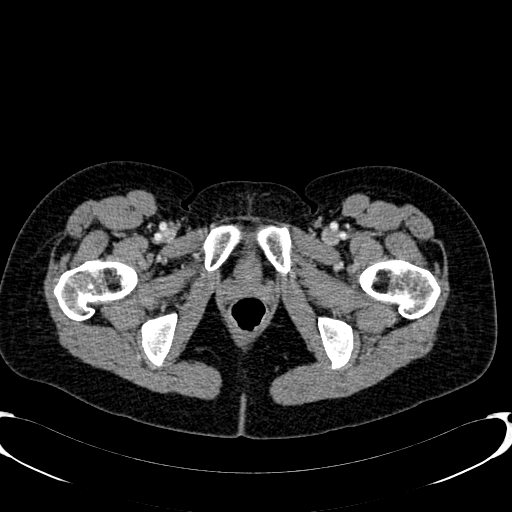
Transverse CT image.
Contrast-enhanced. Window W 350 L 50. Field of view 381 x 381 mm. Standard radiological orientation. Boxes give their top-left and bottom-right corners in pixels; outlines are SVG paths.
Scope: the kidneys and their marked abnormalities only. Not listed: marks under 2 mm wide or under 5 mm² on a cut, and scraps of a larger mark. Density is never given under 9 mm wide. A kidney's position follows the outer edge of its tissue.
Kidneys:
This slice is roughly 21 cm below the level of the kidneys and shows no kidney.